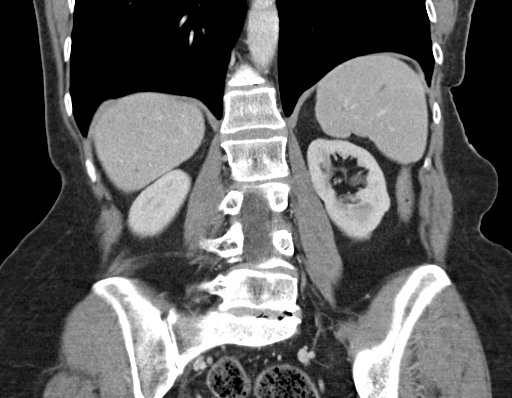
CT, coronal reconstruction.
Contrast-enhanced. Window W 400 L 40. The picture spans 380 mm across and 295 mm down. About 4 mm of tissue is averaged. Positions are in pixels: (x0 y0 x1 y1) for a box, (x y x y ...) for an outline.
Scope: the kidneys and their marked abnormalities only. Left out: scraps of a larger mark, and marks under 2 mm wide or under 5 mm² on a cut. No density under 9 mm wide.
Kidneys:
The right renal parenchyma is at (127 168 192 237). Left kidney tissue: (305 136 392 241).
No focal lesion is recorded in either kidney on this cut.